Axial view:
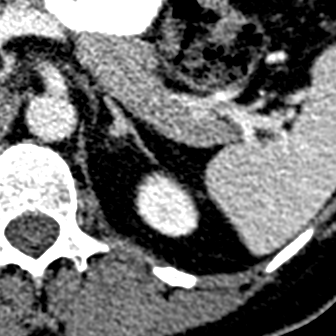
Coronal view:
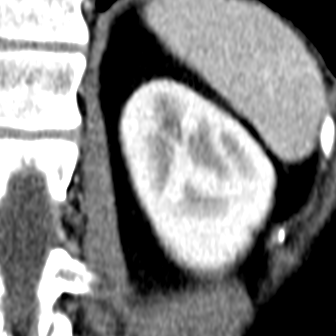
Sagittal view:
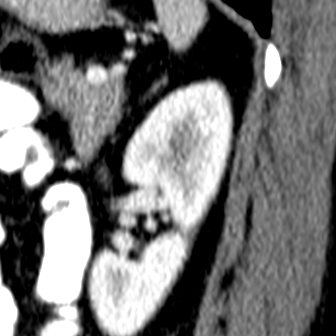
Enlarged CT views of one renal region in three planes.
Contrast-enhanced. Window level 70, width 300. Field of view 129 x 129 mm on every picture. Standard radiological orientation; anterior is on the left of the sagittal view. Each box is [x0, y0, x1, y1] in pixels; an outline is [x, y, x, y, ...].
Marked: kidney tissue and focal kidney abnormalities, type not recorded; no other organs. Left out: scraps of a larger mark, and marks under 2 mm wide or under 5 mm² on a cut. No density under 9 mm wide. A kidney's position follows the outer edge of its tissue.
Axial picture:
Left kidney tissue: outline [159, 172, 164, 173, 164, 175, 169, 178, 173, 178, 175, 182, 189, 194, 191, 198, 191, 204, 195, 206, 197, 210, 197, 222, 195, 224, 195, 228, 183, 233, 179, 237, 174, 237, 170, 233, 153, 229, 150, 224, 144, 220, 140, 209, 137, 207, 137, 192, 140, 191, 142, 181, 145, 178, 155, 176, 156, 173]; the slice crosses its upper pole.
The left kidney shows no marked focal lesion here.
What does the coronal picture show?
Left kidney tissue: outline [159, 76, 168, 77, 181, 84, 187, 85, 205, 99, 212, 101, 217, 106, 224, 109, 242, 125, 253, 139, 256, 140, 263, 149, 268, 161, 272, 166, 275, 184, 273, 189, 273, 201, 267, 218, 253, 236, 243, 255, 233, 265, 218, 273, 199, 272, 184, 265, 172, 255, 153, 226, 148, 213, 141, 203, 130, 175, 128, 162, 123, 153, 121, 123, 128, 101, 141, 85, 145, 84, 151, 78].
No focal abnormality is marked in the left kidney on this image.
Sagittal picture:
Left kidney tissue: outline [206, 79, 216, 81, 220, 84, 226, 94, 231, 109, 230, 149, 221, 180, 212, 201, 199, 223, 186, 236, 187, 252, 181, 263, 181, 267, 176, 275, 175, 280, 153, 314, 145, 324, 131, 335, 110, 335, 96, 321, 88, 295, 92, 262, 98, 258, 99, 253, 105, 251, 114, 252, 121, 257, 136, 260, 142, 255, 152, 241, 164, 234, 176, 231, 176, 224, 171, 219, 168, 204, 162, 197, 158, 193, 156, 194, 149, 190, 137, 189, 125, 178, 124, 163, 127, 149, 134, 134, 161, 100, 185, 85, 193, 84].
The left kidney shows no marked focal lesion here.